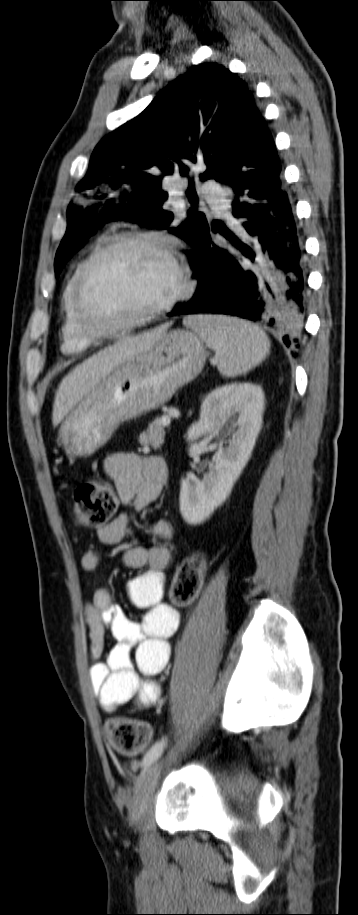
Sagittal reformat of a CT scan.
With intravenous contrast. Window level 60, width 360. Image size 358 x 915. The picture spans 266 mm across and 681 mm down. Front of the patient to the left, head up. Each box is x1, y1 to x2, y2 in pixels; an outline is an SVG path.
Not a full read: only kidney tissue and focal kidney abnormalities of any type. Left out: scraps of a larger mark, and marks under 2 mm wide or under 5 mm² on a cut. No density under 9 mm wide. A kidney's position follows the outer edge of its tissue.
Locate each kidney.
Left kidney tissue: outline M240 382H250L255 385H259L263 391L264 411L259 434L256 439L251 456L226 500L203 522L199 524H189L184 520L180 512V490L182 480L183 478L187 480H191L194 484L197 480H201L204 478L203 476L208 471L214 454L220 446L226 444L230 437L229 429L231 423L229 421H226L217 433L207 434L196 441H189L187 437L188 431L190 427L199 419L204 399L210 392L218 387L231 383Z.
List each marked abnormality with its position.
No lesion is recorded in the left kidney on this cut.